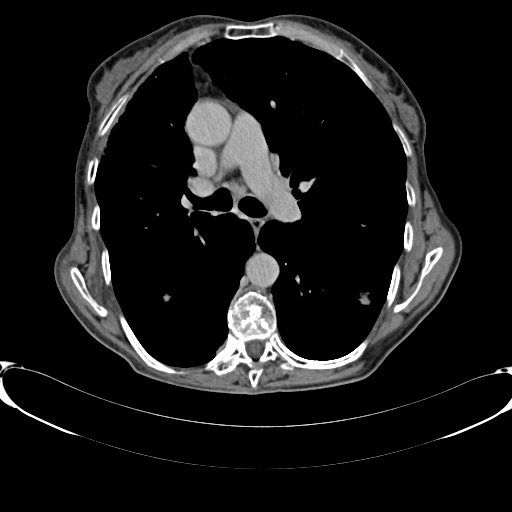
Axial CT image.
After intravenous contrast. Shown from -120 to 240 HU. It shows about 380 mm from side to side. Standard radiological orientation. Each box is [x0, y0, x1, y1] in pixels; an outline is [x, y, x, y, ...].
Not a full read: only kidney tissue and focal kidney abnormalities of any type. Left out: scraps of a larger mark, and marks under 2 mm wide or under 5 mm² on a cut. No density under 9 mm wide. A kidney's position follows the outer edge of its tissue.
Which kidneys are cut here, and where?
No kidney is on this slice, which lies roughly 11 cm above the level of the kidneys.
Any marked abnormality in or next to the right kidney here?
No.
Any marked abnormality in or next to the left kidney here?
No.